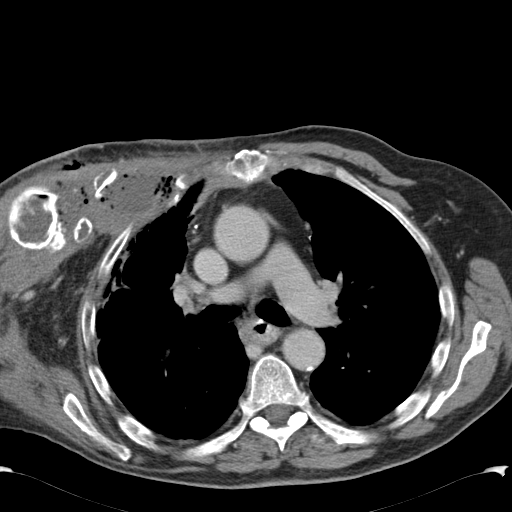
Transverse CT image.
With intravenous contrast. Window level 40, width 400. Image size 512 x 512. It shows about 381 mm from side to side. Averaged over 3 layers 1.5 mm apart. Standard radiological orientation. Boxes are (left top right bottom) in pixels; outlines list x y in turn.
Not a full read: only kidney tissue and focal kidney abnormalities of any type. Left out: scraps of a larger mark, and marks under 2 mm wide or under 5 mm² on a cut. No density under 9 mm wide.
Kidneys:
No kidney is on this slice, which lies roughly 16 cm above the level of the kidneys.